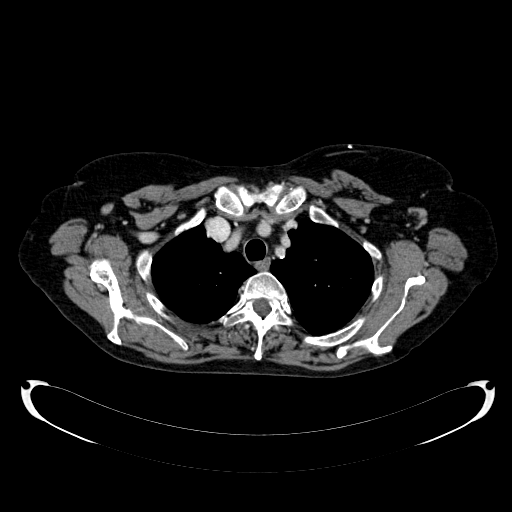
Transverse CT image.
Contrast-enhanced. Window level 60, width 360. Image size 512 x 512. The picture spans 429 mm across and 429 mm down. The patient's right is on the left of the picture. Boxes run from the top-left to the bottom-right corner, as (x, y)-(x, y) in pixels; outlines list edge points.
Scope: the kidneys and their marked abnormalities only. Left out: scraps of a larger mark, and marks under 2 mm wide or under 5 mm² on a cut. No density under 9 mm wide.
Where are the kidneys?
This slice is roughly 21 cm above the level of the kidney and shows no kidney.
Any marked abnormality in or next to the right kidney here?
No.
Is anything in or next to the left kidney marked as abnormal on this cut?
No.